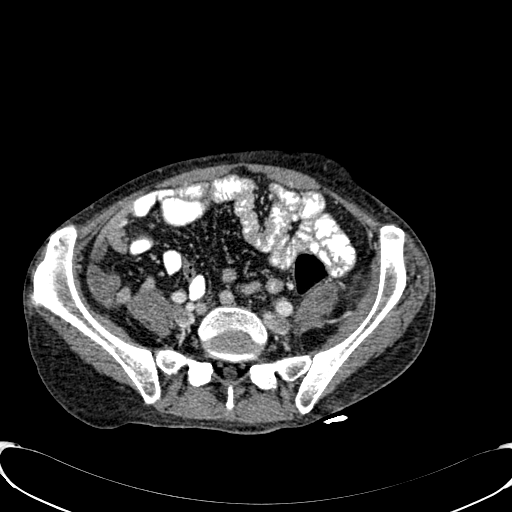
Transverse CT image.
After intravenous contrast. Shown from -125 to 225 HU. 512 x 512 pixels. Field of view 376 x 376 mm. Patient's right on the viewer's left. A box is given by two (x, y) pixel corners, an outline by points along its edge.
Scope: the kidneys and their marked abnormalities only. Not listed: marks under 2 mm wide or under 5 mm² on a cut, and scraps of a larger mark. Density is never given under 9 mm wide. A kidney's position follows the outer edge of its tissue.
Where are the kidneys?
This slice is about 6 cm below the level of the kidneys and shows no kidney.
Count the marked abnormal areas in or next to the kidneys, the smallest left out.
None.